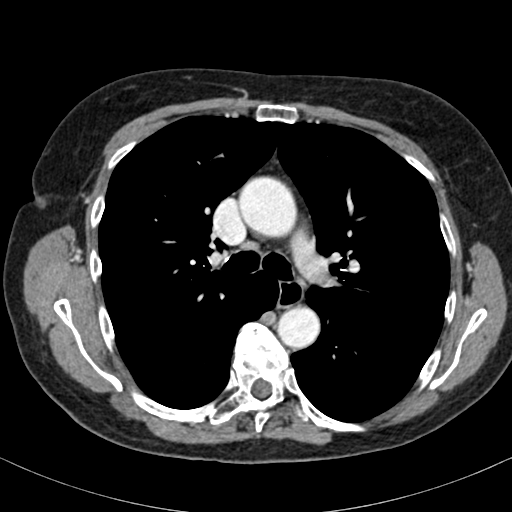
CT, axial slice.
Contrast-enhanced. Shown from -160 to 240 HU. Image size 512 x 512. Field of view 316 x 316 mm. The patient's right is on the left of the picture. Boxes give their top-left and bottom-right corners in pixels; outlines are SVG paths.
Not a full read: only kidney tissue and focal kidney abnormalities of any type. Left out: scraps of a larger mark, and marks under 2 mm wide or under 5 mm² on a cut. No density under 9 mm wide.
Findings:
This slice is roughly 10 cm above the level of the kidneys and shows no kidney.